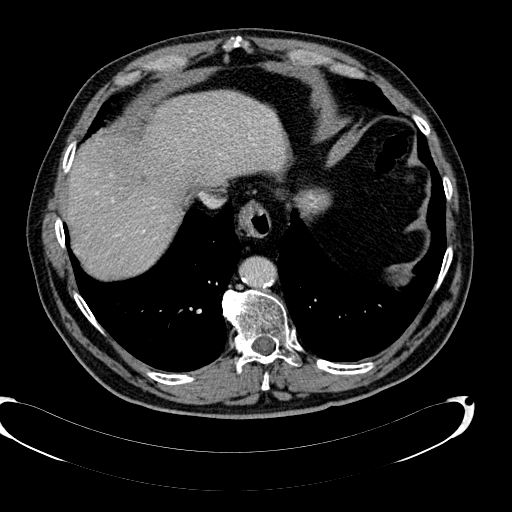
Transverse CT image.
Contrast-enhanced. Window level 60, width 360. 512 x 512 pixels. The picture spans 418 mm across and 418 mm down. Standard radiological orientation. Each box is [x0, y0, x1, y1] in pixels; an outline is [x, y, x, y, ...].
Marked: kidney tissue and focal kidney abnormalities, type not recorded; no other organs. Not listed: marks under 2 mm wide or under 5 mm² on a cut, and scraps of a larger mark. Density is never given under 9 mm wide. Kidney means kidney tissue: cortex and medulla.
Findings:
The slice lies above the level of the kidneys, by roughly 6 cm; no kidney tissue is cut.